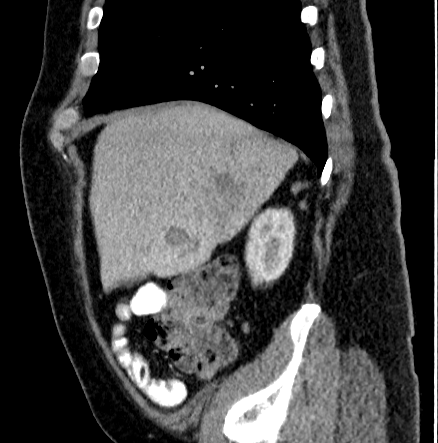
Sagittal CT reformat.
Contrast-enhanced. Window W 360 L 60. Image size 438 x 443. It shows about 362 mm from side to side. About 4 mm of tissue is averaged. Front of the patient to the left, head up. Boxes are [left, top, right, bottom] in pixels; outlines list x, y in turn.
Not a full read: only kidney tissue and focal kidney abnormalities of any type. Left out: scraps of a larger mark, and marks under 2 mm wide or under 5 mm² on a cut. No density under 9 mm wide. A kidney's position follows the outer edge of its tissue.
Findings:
Right kidney tissue: outline [268, 209, 283, 209, 290, 211, 295, 224, 292, 240, 292, 254, 288, 265, 277, 279, 270, 283, 257, 283, 251, 278, 246, 261, 246, 249, 249, 233, 253, 223, 263, 211].
No focal abnormality is marked in the right kidney on this image.